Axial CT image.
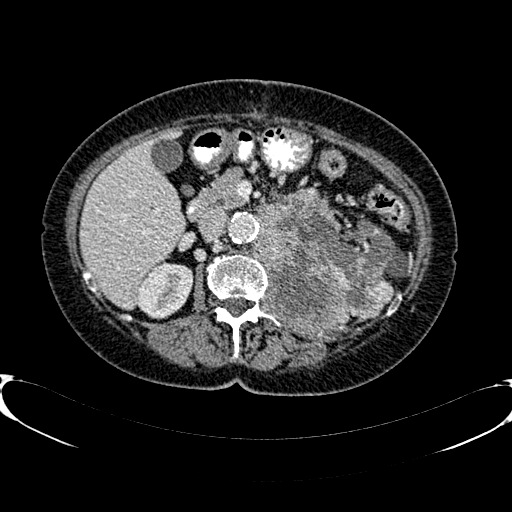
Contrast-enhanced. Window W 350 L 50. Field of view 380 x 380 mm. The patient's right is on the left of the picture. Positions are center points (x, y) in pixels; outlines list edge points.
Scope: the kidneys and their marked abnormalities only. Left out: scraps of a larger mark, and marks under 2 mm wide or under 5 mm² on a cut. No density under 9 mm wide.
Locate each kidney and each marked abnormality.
Right kidney tissue: outline (162, 263) (185, 265) (187, 268) (191, 269) (191, 271) (193, 272) (193, 286) (191, 287) (190, 294) (187, 297) (186, 302) (181, 307) (181, 309) (169, 315) (166, 318) (154, 319) (151, 318) (149, 315) (144, 314) (140, 310) (139, 306) (137, 305) (137, 294) (139, 293) (141, 283) (144, 281) (144, 279) (147, 277) (152, 269), cut through its upper third. No left kidney on this image.
No focal lesion is recorded in the right kidney on this cut.